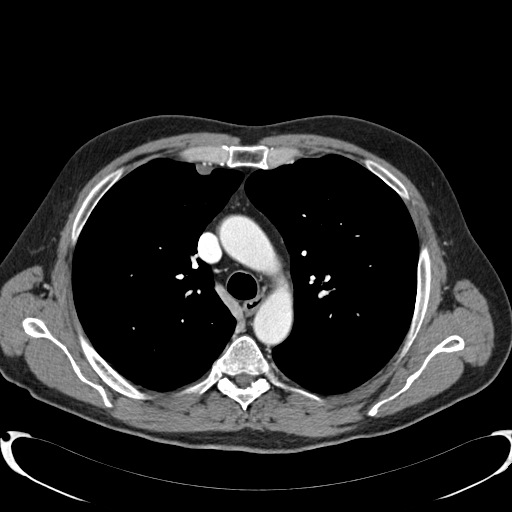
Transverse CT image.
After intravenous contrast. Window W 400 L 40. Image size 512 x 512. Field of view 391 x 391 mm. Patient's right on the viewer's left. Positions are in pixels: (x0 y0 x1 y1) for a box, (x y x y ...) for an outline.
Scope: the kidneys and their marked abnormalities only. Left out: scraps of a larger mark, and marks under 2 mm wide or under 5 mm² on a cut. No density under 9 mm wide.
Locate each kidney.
No kidney is on this slice, which lies about 22 cm above the level of the kidney.
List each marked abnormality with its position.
None.